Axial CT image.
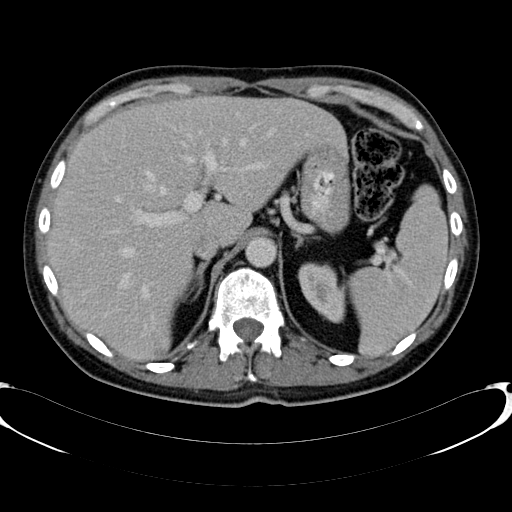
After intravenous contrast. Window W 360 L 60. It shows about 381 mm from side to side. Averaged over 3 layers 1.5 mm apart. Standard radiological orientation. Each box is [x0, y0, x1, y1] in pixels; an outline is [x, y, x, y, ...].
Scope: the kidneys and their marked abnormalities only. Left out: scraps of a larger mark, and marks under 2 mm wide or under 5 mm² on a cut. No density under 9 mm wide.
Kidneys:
No right kidney on this image. Left kidney tissue: [296, 261, 346, 325]; the slice crosses its upper pole.
No focal abnormality is marked in the left kidney on this image.